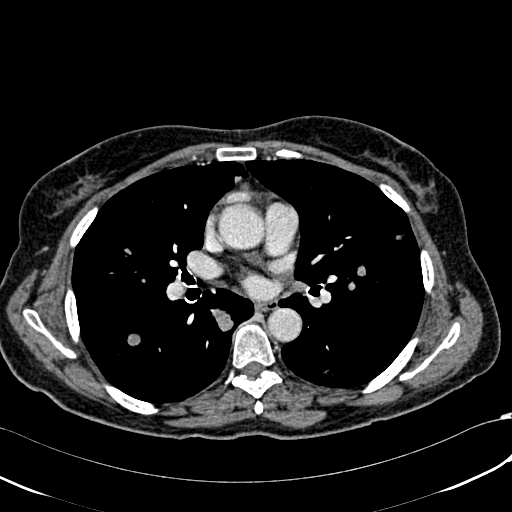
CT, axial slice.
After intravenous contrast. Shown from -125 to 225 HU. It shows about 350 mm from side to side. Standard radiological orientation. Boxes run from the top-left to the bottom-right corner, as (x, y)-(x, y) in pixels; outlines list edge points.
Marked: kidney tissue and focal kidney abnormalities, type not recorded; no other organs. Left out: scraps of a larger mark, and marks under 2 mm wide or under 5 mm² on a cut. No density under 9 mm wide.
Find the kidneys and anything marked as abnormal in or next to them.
The slice lies above the level of the kidneys, by roughly 14 cm; no kidney tissue is cut.